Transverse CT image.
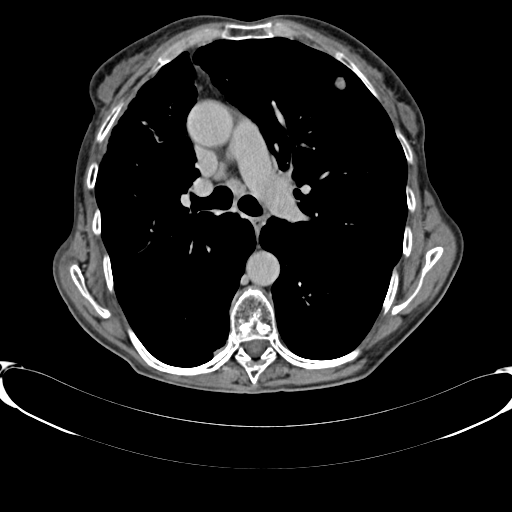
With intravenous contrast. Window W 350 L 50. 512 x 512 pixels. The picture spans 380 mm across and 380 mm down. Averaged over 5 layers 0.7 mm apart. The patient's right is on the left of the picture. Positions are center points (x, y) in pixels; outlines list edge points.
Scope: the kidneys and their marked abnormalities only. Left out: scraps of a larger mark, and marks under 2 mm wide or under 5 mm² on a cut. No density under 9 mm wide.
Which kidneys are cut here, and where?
This slice is roughly 11 cm above the level of the kidneys and shows no kidney.
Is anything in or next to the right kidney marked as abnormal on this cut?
No.
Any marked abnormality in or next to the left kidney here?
No.